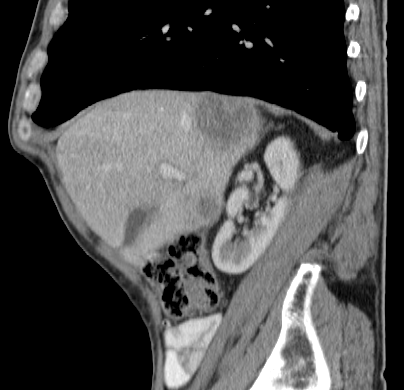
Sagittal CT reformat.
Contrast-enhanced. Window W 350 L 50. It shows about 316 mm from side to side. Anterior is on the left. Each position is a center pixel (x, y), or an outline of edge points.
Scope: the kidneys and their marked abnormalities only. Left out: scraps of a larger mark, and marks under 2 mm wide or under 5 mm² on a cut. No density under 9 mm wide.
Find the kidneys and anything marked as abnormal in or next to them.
Right kidney tissue: in two parts, outline (238, 188) (246, 188) (250, 196) (248, 202) (232, 218) (232, 220) (235, 225) (235, 235) (233, 238) (235, 240) (241, 236) (244, 229) (252, 228) (255, 219) (263, 213) (268, 207) (271, 208) (278, 198) (287, 197) (289, 204) (284, 219) (278, 227) (271, 242) (257, 261) (247, 271) (242, 274) (227, 275) (219, 271) (214, 265) (212, 259) (212, 248) (217, 234) (225, 221) (230, 216) (227, 209) (230, 196) (232, 192) and outline (278, 138) (286, 138) (290, 141) (299, 162) (299, 173) (297, 176) (297, 180) (293, 189) (290, 191) (283, 191) (281, 189) (272, 177) (264, 159) (267, 147).
No focal abnormality is marked in the right kidney on this image.